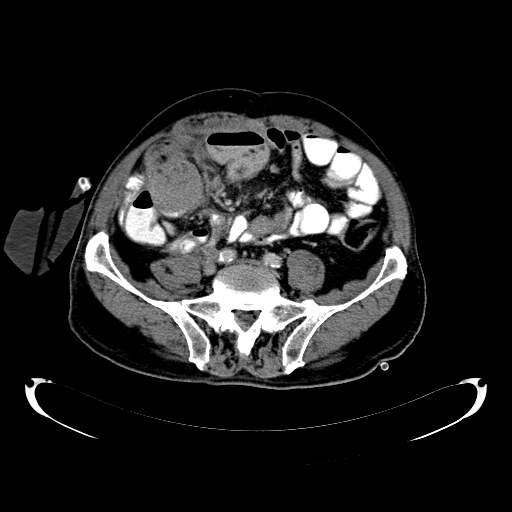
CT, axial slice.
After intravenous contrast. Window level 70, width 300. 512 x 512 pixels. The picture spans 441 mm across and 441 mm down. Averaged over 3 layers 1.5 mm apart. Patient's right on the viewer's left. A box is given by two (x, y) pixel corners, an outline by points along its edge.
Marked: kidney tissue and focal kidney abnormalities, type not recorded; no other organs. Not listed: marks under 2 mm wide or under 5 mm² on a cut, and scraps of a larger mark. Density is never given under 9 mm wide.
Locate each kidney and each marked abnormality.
The slice lies below the level of the kidneys, by less than 3 cm; no kidney tissue is cut.